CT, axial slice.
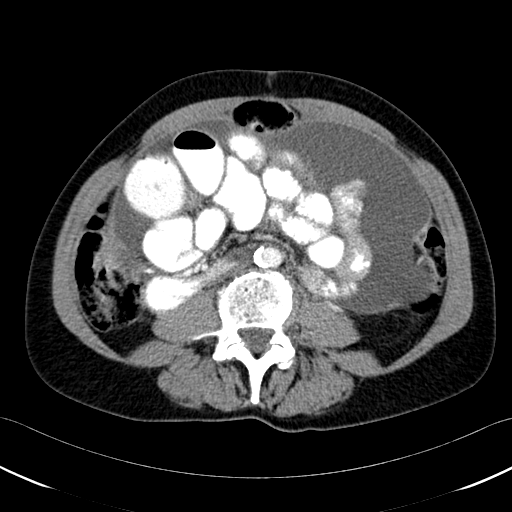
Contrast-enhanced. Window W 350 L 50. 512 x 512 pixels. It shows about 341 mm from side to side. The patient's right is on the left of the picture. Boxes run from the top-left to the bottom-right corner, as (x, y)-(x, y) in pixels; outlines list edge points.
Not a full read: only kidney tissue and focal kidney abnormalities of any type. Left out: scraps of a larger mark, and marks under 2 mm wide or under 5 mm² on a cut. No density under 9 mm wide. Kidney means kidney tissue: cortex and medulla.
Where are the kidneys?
This slice is less than 3 cm below the level of the kidneys and shows no kidney.
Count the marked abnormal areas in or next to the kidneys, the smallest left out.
None.